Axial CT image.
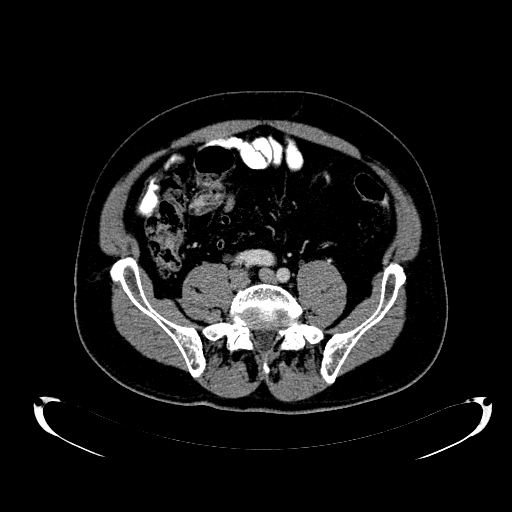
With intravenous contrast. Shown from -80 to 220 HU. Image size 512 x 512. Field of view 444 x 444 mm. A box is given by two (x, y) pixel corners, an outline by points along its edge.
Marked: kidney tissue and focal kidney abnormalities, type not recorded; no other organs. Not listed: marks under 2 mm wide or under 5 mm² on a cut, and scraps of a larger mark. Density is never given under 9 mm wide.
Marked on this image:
The slice lies below the level of the kidneys, by roughly 5 cm; no kidney tissue is cut.